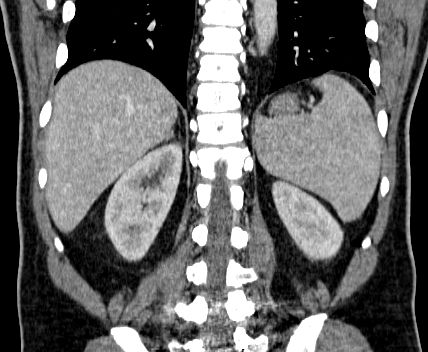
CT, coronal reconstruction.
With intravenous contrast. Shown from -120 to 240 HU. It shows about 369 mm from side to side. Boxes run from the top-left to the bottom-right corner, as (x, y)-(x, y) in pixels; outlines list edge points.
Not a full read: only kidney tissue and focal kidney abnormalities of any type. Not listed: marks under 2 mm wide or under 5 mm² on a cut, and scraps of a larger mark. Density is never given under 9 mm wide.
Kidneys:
Right kidney tissue: (102, 141)-(184, 263). Left kidney tissue: (271, 179)-(344, 260).
No focal abnormality is recorded in the left kidney on this cut.